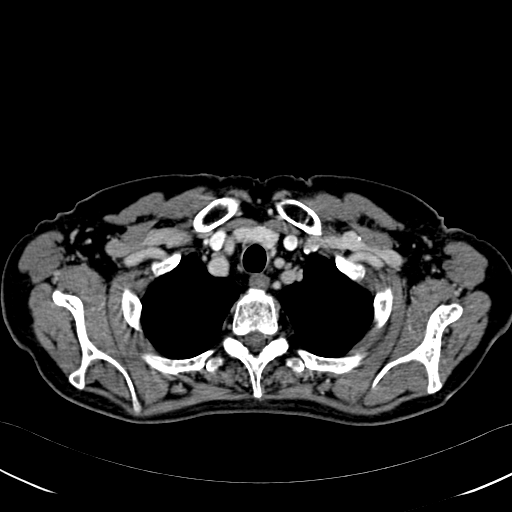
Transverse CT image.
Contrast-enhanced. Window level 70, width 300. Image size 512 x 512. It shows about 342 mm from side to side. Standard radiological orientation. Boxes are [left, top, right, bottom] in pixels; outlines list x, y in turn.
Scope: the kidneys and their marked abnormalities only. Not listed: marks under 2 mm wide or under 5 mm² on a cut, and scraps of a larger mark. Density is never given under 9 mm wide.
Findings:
The slice lies above the level of the kidneys, by about 24 cm; no kidney tissue is cut.